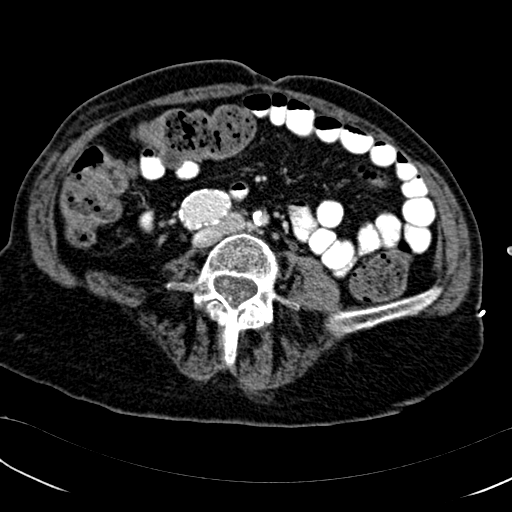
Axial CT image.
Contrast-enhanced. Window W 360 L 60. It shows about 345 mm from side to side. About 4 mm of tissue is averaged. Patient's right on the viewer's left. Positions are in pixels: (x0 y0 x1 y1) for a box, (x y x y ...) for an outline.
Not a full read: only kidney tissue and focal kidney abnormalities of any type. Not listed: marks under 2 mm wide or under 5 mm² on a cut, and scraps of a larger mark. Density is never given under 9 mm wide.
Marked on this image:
This slice is about 3 cm below the level of the kidney and shows no kidney.